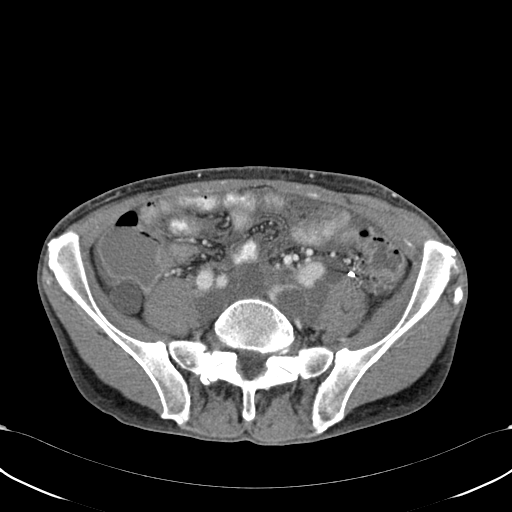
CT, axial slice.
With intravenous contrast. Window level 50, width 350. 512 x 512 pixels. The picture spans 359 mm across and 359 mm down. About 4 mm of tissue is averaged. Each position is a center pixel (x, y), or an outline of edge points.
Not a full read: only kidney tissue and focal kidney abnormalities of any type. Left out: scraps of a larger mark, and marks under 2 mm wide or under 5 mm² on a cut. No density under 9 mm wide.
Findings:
The slice lies below the level of the kidney, by about 4 cm; no kidney tissue is cut.